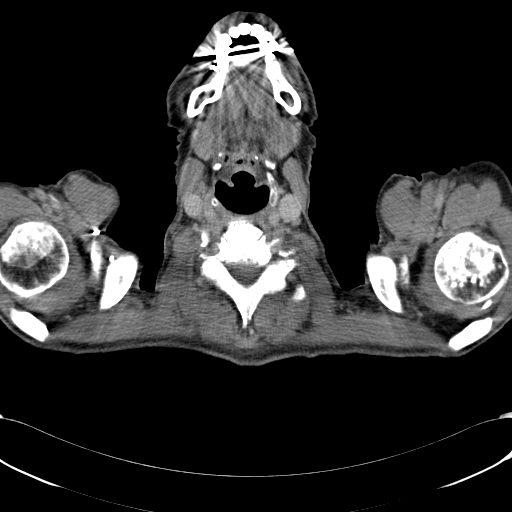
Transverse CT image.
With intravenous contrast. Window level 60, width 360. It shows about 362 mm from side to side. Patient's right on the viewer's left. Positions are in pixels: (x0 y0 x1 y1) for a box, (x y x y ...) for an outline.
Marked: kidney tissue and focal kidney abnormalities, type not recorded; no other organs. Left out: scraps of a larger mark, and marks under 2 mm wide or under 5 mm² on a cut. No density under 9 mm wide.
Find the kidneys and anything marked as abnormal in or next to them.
This slice is about 31 cm above the level of the kidneys and shows no kidney.